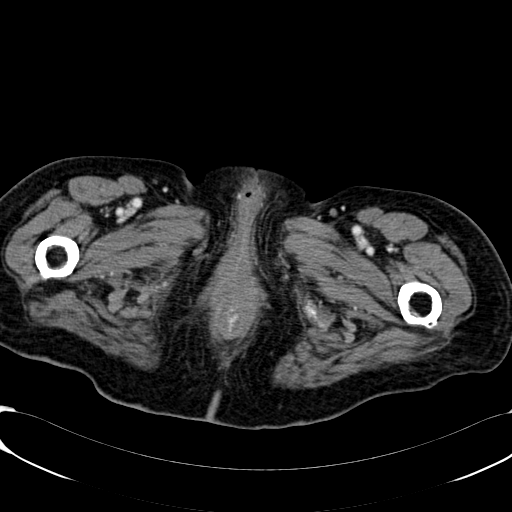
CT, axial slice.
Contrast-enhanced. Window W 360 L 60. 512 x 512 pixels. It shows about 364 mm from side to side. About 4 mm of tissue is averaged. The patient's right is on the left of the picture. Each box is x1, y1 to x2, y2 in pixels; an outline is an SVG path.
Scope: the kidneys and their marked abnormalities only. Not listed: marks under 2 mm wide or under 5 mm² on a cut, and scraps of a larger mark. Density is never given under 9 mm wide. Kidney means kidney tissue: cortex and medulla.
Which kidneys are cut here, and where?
The slice lies below the level of the kidneys, by roughly 22 cm; no kidney tissue is cut.
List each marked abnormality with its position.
None.